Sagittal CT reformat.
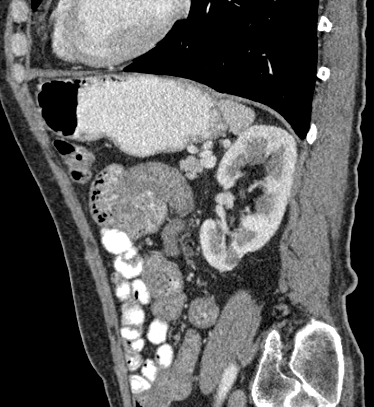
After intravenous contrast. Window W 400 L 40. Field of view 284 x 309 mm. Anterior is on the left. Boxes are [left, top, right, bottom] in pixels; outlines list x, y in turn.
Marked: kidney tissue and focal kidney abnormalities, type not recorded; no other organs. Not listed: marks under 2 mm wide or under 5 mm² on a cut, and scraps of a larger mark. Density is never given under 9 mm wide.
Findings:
Left kidney tissue: outline [254, 125, 279, 126, 286, 130, 287, 132, 291, 133, 295, 138, 295, 145, 297, 147, 297, 164, 295, 166, 293, 181, 291, 183, 290, 194, 284, 215, 273, 236, 260, 249, 245, 255, 232, 270, 220, 272, 212, 267, 203, 255, 201, 246, 201, 228, 206, 220, 218, 220, 219, 231, 222, 235, 222, 238, 225, 242, 228, 242, 233, 232, 239, 228, 241, 218, 245, 212, 252, 212, 256, 207, 257, 200, 264, 195, 264, 190, 261, 185, 261, 181, 265, 177, 266, 172, 269, 168, 270, 159, 268, 157, 264, 157, 261, 160, 253, 160, 242, 166, 239, 171, 240, 175, 237, 177, 234, 184, 231, 187, 220, 185, 216, 178, 219, 165, 222, 161, 224, 154, 230, 149, 236, 139, 244, 130].
Focal abnormality of the left kidney, at [225, 245, 233, 255]; only its edge is cut here.